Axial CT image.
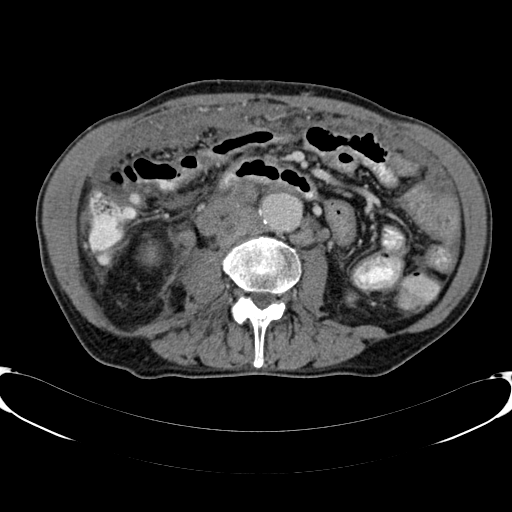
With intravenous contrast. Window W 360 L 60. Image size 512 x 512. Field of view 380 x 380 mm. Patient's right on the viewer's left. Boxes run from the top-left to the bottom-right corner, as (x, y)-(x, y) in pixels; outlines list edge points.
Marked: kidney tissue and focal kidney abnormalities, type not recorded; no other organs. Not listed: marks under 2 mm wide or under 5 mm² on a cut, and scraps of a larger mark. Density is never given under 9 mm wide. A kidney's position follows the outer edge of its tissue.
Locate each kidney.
Right kidney tissue: outline (144, 244) (150, 244) (152, 246) (156, 247) (158, 250) (157, 260) (152, 265) (149, 265) (144, 261) (141, 261) (139, 259) (139, 249) (141, 245). Left kidney tissue: outline (346, 290) (352, 290) (356, 292) (358, 296) (356, 307) (350, 307) (346, 305) (344, 298) (344, 294), cut through its lower third.
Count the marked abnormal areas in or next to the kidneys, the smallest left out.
None.
No focal abnormality is marked in either kidney on this image.